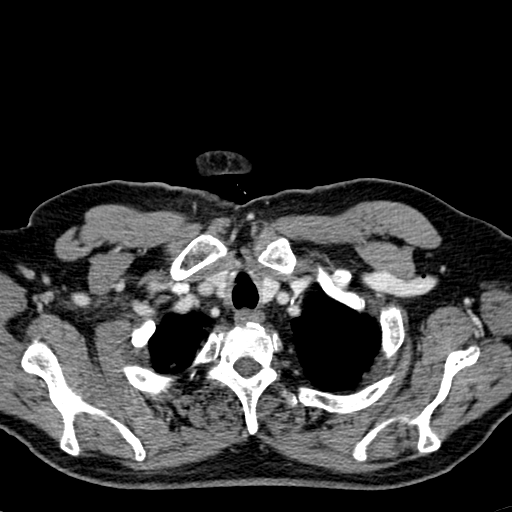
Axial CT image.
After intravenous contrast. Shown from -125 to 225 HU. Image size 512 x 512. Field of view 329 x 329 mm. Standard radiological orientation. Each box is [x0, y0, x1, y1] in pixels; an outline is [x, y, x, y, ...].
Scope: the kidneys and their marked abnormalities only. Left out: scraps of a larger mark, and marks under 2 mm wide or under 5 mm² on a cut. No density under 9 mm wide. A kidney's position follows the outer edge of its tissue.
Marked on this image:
No kidney is on this slice, which lies about 21 cm above the level of the kidneys.